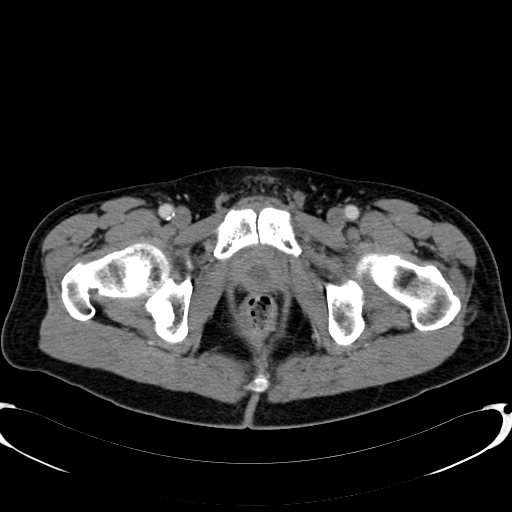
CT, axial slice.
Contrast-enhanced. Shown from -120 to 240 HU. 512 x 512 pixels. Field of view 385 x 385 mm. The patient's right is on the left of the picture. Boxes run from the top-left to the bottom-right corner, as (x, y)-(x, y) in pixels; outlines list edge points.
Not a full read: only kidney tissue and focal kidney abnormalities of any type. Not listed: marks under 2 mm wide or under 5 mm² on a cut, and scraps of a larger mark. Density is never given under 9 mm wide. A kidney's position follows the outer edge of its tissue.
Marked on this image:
The slice lies below the level of the kidneys, by roughly 18 cm; no kidney tissue is cut.